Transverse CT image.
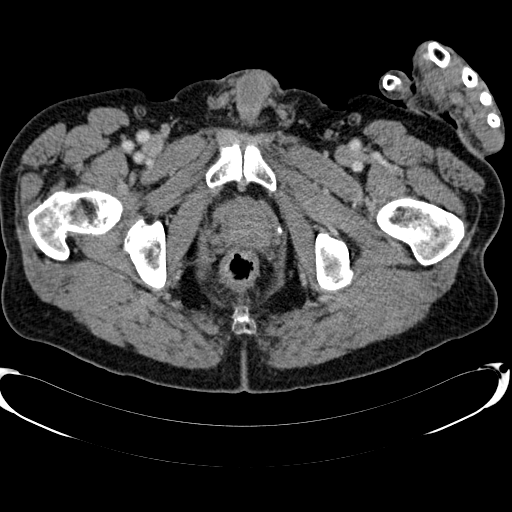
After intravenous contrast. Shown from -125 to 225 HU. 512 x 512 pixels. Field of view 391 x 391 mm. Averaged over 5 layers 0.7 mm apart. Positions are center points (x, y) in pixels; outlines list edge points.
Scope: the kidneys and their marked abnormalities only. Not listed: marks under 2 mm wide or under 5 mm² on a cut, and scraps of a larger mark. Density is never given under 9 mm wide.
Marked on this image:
This slice is about 20 cm below the level of the kidneys and shows no kidney.